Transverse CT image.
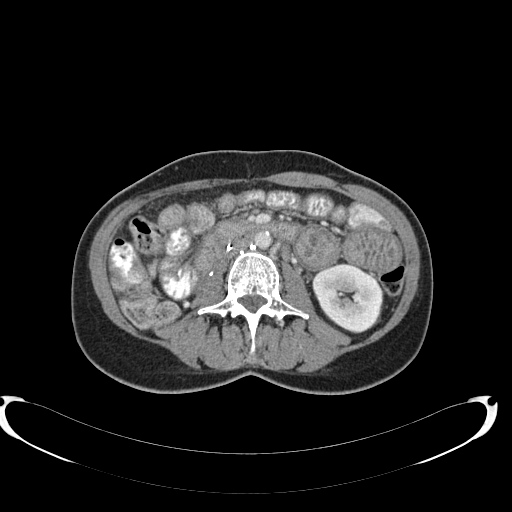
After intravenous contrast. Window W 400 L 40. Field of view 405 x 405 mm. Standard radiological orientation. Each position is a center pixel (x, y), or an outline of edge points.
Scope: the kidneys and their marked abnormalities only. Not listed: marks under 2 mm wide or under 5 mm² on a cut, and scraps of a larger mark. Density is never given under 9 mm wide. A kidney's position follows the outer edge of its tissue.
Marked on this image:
The right renal fossa holds no kidney. Left kidney tissue: outline (338, 265) (350, 265) (352, 267) (359, 269) (363, 273) (371, 277) (381, 289) (382, 304) (379, 315) (377, 319) (365, 330) (353, 332) (339, 325) (323, 310) (320, 304) (320, 300) (313, 289) (313, 282) (317, 274), at the level of its lower pole.
The left kidney shows no marked focal lesion here.